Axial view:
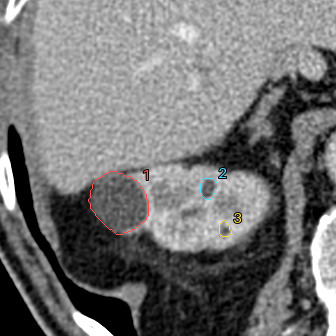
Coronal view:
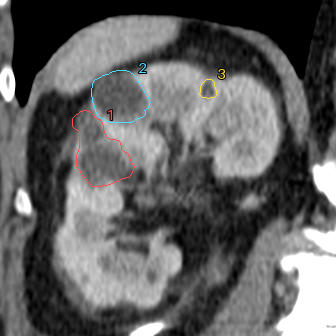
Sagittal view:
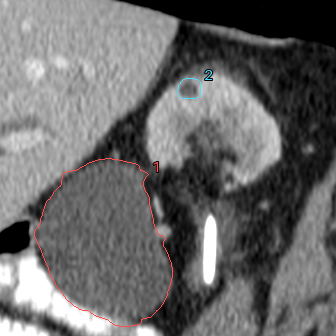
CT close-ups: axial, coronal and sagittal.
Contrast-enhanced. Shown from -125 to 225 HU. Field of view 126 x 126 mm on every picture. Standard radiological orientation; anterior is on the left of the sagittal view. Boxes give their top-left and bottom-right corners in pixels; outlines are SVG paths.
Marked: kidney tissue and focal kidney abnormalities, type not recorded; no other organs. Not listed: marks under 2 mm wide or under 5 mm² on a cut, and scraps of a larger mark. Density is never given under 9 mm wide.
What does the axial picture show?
Right kidney tissue: outline M157 166H183L188 171L194 166H211L213 168H225L230 171H241L243 173H248L257 178L269 194V209L267 211V218L258 229L257 233L248 240L237 244H230L218 251H198L196 249H192L190 251H159L144 238L136 235H126L125 232L134 228L143 221L147 215V202L145 200V195L138 184L129 177L136 173H148Z.
1. The right kidney has a focal abnormality of 23 x 20 mm, lateral part, average density 5 HU, near water density, lower than the kidney tissue beside it (about 105 HU).
2. 7 x 6 mm focal abnormality of the right kidney.
3. The right kidney has a focal abnormality of 5 x 3 mm, posteromedial part.
Marked but not outlined on the picture:
Right renal focal abnormality, at x1=182 y1=157 x2=195 y2=173; smaller than 5 mm in this plane.
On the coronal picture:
Right kidney tissue: outline M162 60H194L199 61L210 71L215 73L230 74L246 72L258 78L277 105L281 127L283 130L281 141L274 159L262 171L248 178L231 177L222 173L219 169L216 156L224 143L214 133H210L207 136L205 143L202 146H196L180 136L178 124L171 118L163 117L156 121L154 124L161 134V148L159 153L152 163L151 168L131 178L124 204L121 207L112 228L115 234L120 238V249L123 252L144 255L149 250L146 245L153 237H159L165 244L171 245L177 250L179 253V264L173 274L168 288L151 308L139 309L133 306H114L102 310L94 309L80 293L71 287L72 283L67 279L68 274L65 268L64 259L56 248L55 243L57 227L60 218L64 214V206L67 195V178L71 172L70 161L72 133L74 129L81 130V150L78 156V165L92 184H105L121 177L128 176L133 167L127 156L120 151L119 144L117 142L107 140L102 132L101 124L89 113L81 111L83 106L91 98H94L97 111L107 120H133L136 117L141 116L143 114V110L148 104V101L137 84L135 78L129 70L140 68Z.
1. 30 x 18 mm focal abnormality of the right kidney, lateral part.
2. 22 x 20 mm focal abnormality of the right kidney.
3. 6 x 6 mm focal abnormality of the right kidney.
Marked but not outlined on the picture:
Focal abnormality of the right kidney, outline M56 249H59L61 255L65 260V266L68 272V278L73 282L72 286L87 299L93 308L97 310L98 316L96 317L83 316L82 311L75 305H73L66 296L64 287L58 281L51 264V258Z; only its edge is cut here.
Focal abnormality of the right kidney, 5 x 4 mm, at x1=145 y1=267 x2=160 y2=285.
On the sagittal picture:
Right kidney tissue: outline M207 64L220 65L224 68L230 69L237 76L241 77L267 109L281 133V151L278 160L269 165L262 177L257 181H253L246 185L226 183L234 178L237 166V157L229 144L228 135L220 127L213 123L208 124L189 136L184 155L176 157L168 164L164 165L153 164L150 159L145 134L153 105L168 88L190 69Z.
1. Focal abnormality of the right kidney, 62 x 46 mm.
2. 8 x 8 mm focal abnormality of the right kidney.
Axial x1=200 y1=178 x2=218 y2=200, coronal x1=199 y1=79 x2=218 y2=99 and sagittal x1=177 y1=78 x2=201 y2=99 show the same focal abnormality: right kidney, 6 mm wide, 7 mm deep and 6 mm tall on these cuts.